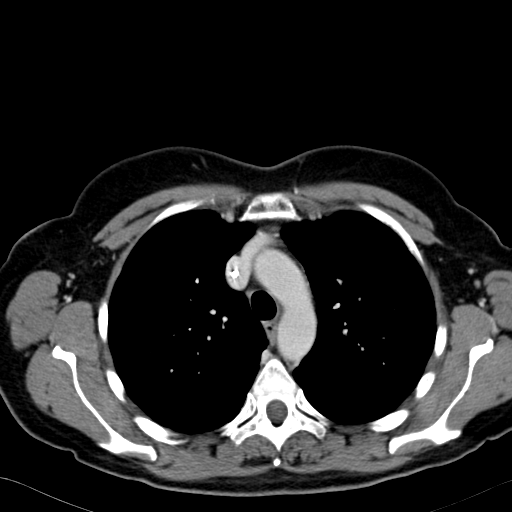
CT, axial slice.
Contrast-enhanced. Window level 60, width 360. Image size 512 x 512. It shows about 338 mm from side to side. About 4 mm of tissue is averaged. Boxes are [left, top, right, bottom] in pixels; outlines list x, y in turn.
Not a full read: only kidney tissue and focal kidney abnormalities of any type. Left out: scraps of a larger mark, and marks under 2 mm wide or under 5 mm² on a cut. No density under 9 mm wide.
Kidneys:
This slice is about 17 cm above the level of the kidneys and shows no kidney.